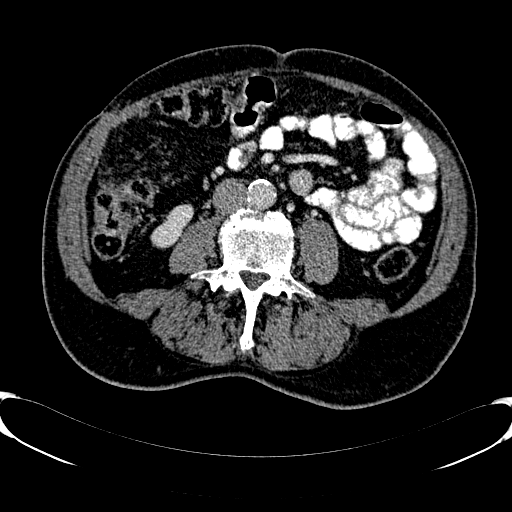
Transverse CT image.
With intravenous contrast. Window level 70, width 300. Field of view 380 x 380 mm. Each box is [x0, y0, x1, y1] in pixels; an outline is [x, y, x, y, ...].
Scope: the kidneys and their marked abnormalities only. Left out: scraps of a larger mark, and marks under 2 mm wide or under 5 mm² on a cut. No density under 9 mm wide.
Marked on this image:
Right kidney tissue: outline [183, 204, 189, 204, 193, 208, 194, 216, 192, 221, 183, 228, 181, 237, 170, 247, 160, 247, 154, 244, 151, 240, 151, 234, 153, 230, 163, 224, 168, 219, 171, 211, 174, 208], cut through its lower pole. The left kidney is not seen on this cut.
No focal lesion is recorded in the right kidney on this cut.